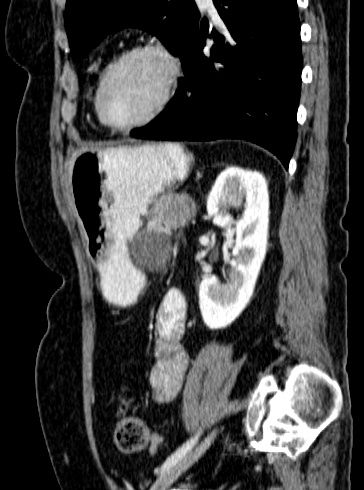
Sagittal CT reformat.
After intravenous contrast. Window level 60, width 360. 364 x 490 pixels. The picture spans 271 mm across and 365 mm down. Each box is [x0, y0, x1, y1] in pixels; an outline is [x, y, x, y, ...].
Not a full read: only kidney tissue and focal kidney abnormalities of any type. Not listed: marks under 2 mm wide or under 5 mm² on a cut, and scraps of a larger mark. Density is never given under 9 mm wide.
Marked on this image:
Left kidney tissue: outline [231, 165, 241, 167, 243, 169, 252, 169, 254, 171, 258, 171, 266, 180, 267, 194, 269, 196, 269, 223, 267, 225, 267, 244, 266, 252, 250, 300, 247, 302, 242, 312, 233, 321, 218, 329, 214, 329, 208, 326, 206, 322, 203, 320, 202, 312, 200, 310, 199, 286, 202, 283, 202, 280, 209, 276, 218, 276, 220, 278, 223, 277, 223, 271, 228, 268, 227, 262, 232, 255, 232, 250, 235, 245, 236, 233, 235, 227, 233, 225, 216, 226, 214, 224, 207, 212, 207, 200, 208, 194, 218, 178, 220, 172, 225, 167, 229, 167].
No focal lesion is recorded in the left kidney on this cut.